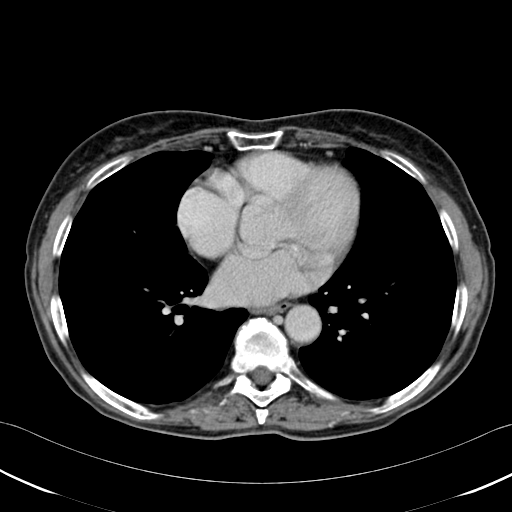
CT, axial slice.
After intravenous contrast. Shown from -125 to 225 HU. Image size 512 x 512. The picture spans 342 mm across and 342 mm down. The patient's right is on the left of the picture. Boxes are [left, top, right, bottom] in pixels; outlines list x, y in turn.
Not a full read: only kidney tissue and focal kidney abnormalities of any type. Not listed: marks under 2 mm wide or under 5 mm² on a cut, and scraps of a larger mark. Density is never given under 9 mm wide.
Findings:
This slice is roughly 11 cm above the level of the kidneys and shows no kidney.